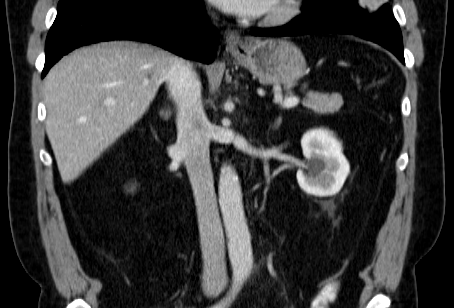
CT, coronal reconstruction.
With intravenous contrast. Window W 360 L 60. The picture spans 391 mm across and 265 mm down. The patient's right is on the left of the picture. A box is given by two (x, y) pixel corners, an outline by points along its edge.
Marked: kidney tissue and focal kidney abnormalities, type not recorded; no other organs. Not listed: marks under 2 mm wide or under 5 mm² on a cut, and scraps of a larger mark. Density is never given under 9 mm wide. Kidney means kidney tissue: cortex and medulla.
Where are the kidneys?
The right kidney is not seen on this cut. Left kidney tissue: outline (312, 129) (325, 129) (331, 132) (341, 143) (342, 152) (349, 164) (349, 172) (345, 182) (340, 191) (334, 196) (319, 198) (312, 195) (308, 195) (302, 188) (300, 188) (298, 184) (297, 171) (308, 162) (309, 168) (312, 169) (312, 172) (321, 172) (324, 167) (325, 162) (319, 157) (311, 157) (311, 160) (307, 161) (304, 156) (303, 149) (301, 147) (302, 136).
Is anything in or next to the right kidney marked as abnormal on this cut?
No.
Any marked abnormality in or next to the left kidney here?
Yes. Focal abnormality of the left kidney, medial part, 16 x 15 mm, at (307, 156)-(327, 173); attenuation near 15 HU, near water density.